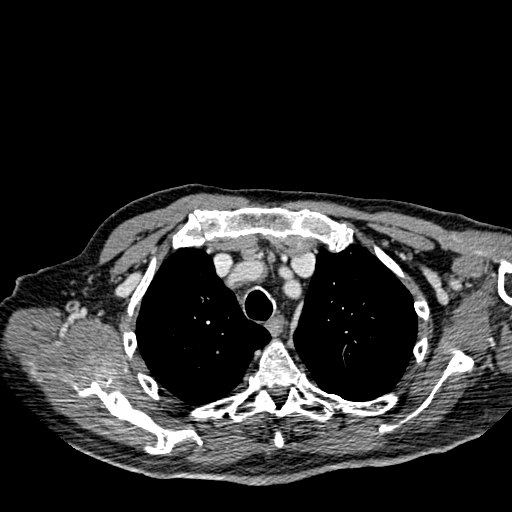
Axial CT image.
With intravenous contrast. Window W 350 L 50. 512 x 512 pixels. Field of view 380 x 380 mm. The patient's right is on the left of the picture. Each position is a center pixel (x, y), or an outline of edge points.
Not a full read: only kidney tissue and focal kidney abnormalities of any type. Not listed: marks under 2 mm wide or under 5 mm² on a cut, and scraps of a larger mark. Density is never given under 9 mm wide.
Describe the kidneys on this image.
No kidney is on this slice, which lies about 22 cm above the level of the kidney.